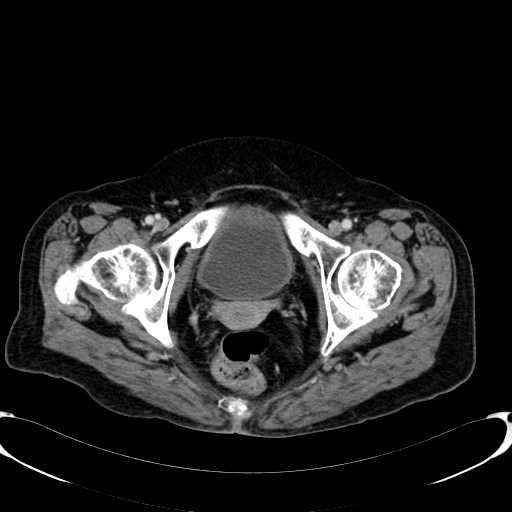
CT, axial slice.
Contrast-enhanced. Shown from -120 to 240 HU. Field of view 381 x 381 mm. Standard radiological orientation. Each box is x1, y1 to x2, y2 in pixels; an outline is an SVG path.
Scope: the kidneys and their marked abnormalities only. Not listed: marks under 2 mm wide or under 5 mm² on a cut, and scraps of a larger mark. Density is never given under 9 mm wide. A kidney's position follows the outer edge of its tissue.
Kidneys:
No kidney is on this slice, which lies about 14 cm below the level of the kidney.